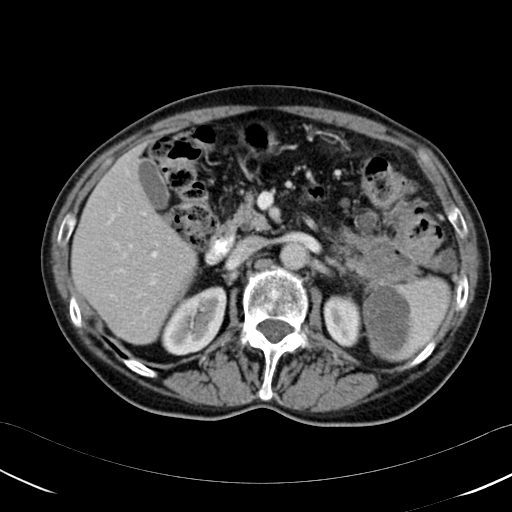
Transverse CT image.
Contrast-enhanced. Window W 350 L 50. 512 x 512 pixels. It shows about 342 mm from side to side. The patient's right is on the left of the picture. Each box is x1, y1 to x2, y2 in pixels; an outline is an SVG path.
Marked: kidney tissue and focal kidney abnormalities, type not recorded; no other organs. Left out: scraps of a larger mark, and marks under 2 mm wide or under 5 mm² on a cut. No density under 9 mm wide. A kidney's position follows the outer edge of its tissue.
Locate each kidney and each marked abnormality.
Right kidney x1=161 y1=285 x2=228 y2=357; the slice crosses its upper third. Left kidney x1=322 y1=296 x2=362 y2=347; the slice crosses its upper third.
No abnormality is recorded in either kidney on this cut.